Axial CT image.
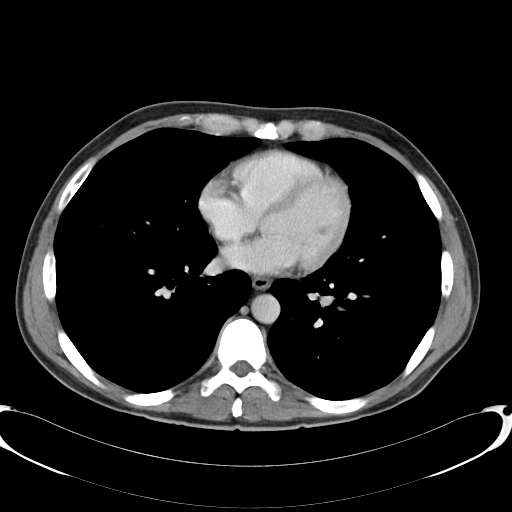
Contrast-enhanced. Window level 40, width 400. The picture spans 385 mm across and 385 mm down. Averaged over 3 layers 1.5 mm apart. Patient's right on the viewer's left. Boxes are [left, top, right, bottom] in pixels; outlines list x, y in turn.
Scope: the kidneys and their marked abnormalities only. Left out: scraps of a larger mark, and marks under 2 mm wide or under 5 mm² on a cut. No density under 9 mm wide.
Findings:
The slice lies above the level of the kidneys, by about 12 cm; no kidney tissue is cut.